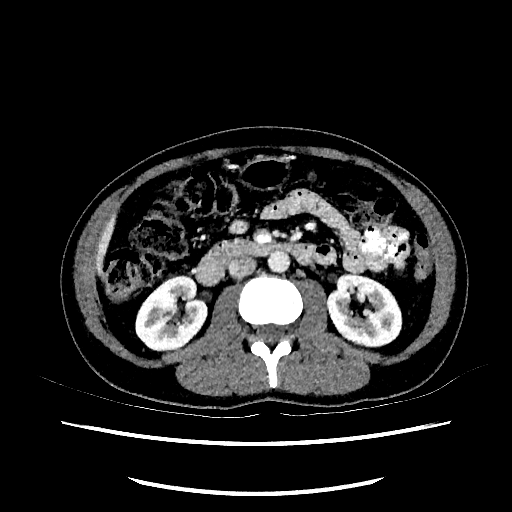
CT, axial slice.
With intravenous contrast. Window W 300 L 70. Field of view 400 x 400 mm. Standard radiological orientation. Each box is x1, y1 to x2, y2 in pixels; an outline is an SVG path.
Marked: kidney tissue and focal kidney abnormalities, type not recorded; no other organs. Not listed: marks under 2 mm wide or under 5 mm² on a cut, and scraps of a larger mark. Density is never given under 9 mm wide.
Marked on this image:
The right renal parenchyma is at x1=133 y1=274 x2=209 y2=352. Left kidney x1=326 y1=273 x2=403 y2=349.
No abnormality is recorded in either kidney on this cut.